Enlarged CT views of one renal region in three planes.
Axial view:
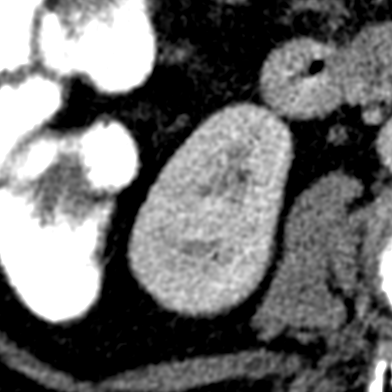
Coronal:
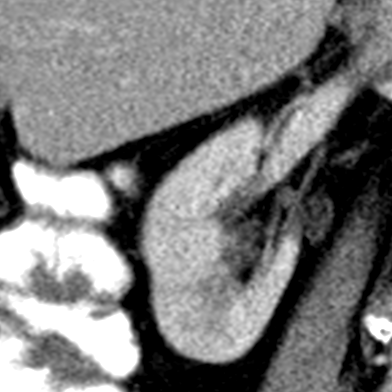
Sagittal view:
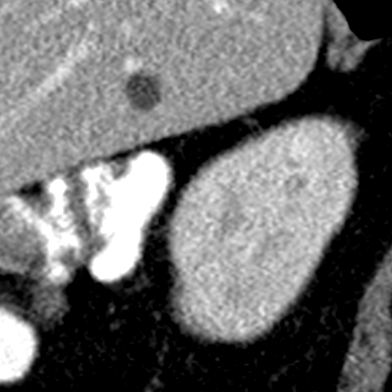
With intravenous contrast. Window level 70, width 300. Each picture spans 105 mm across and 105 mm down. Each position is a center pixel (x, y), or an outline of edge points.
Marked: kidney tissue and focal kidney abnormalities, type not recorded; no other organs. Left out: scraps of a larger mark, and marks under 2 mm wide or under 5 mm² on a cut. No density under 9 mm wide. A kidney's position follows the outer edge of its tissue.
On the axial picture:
Right kidney tissue: outline (234, 105) (259, 105) (282, 121) (292, 140) (292, 162) (287, 174) (277, 218) (274, 249) (265, 275) (253, 290) (230, 308) (209, 316) (192, 316) (150, 297) (141, 288) (130, 271) (126, 246) (138, 208) (155, 176) (169, 157) (210, 118), at the level of its lower pole.
No focal abnormality is marked in the right kidney on this image.
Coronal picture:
Right kidney tissue: outline (247, 119) (257, 120) (263, 132) (263, 143) (259, 152) (259, 172) (253, 185) (244, 190) (221, 217) (222, 221) (237, 236) (236, 242) (222, 258) (223, 268) (228, 280) (234, 285) (249, 286) (256, 283) (260, 278) (261, 256) (278, 242) (288, 230) (295, 230) (300, 235) (299, 257) (288, 286) (266, 330) (245, 356) (226, 365) (191, 363) (178, 356) (155, 315) (149, 294) (152, 278) (140, 245) (143, 228) (141, 216) (175, 164) (220, 131).
The right kidney shows no marked focal abnormality here.
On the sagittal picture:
Right kidney tissue: outline (300, 119) (339, 121) (349, 124) (355, 132) (351, 143) (359, 165) (360, 182) (354, 200) (344, 218) (343, 227) (331, 240) (324, 261) (311, 284) (300, 293) (286, 317) (269, 334) (237, 343) (222, 342) (204, 336) (193, 329) (181, 315) (172, 294) (174, 276) (170, 269) (169, 252) (171, 215) (183, 193) (203, 167) (260, 134).
The right kidney shows no marked focal abnormality here.